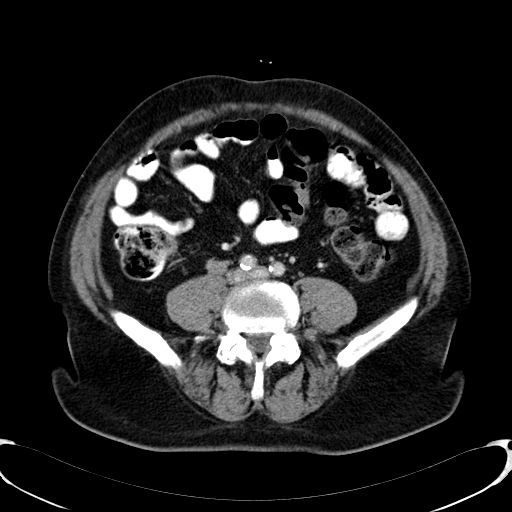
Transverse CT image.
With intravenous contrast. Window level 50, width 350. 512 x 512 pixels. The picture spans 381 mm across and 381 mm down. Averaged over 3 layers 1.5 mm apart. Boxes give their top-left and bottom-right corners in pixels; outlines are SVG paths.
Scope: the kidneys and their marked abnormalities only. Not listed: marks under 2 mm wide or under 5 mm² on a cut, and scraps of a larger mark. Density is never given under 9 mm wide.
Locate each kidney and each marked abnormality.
This slice is about 4 cm below the level of the kidneys and shows no kidney.